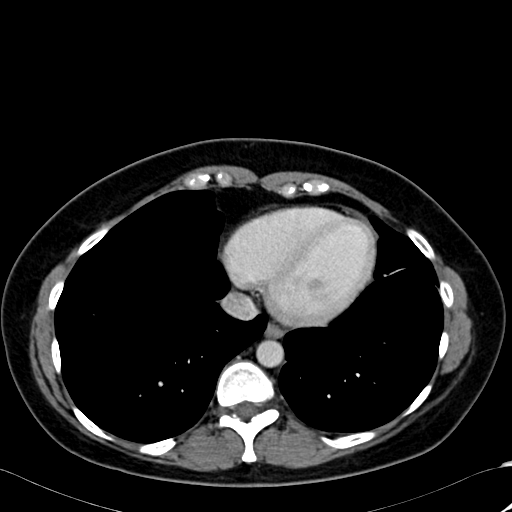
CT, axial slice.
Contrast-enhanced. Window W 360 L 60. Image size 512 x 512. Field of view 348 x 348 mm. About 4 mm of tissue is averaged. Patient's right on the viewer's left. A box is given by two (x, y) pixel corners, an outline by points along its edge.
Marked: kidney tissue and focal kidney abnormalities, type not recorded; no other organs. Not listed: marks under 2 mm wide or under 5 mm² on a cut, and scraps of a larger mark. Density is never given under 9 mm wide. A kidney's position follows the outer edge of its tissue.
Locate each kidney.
This slice is about 5 cm above the level of the kidneys and shows no kidney.
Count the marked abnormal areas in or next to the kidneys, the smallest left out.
None.